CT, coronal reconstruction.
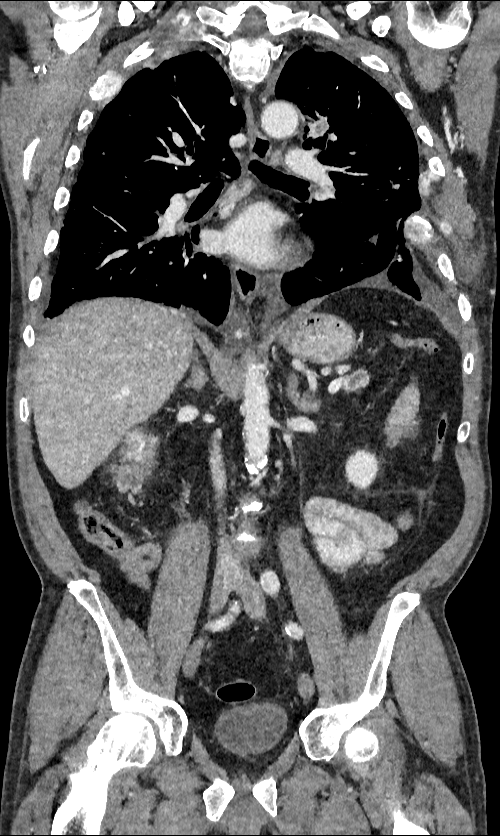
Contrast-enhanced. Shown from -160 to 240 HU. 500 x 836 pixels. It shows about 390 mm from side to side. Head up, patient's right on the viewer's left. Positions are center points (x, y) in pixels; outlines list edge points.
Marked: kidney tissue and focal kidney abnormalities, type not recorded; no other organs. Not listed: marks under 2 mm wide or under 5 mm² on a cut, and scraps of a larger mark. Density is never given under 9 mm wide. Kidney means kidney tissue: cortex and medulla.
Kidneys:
Right kidney tissue: outline (134, 431) (139, 431) (145, 436) (154, 438) (153, 456) (149, 463) (150, 474) (142, 479) (139, 476) (140, 474) (138, 472) (136, 472) (134, 474) (130, 473) (133, 468) (131, 466) (126, 466) (124, 468) (128, 473) (122, 477) (123, 480) (120, 482) (121, 485) (118, 485) (116, 483) (116, 478) (119, 472) (115, 466) (121, 463) (122, 452) (128, 441) (128, 436). Left kidney tissue: outline (360, 450) (369, 451) (372, 453) (375, 456) (378, 465) (375, 480) (369, 487) (365, 489) (359, 489) (353, 486) (347, 480) (347, 477) (345, 475) (345, 466) (347, 464) (349, 457) (355, 452).
Focal abnormality of the right kidney, lower third, 18 x 11 mm, at center (131, 479); about 30 HU inside. 7 x 4 mm focal abnormality of the right kidney, at center (128, 468).
No focal abnormality is recorded in the left kidney on this cut.
Summary: two separate marked areas; the largest, on the right, measures 18 x 11 mm.